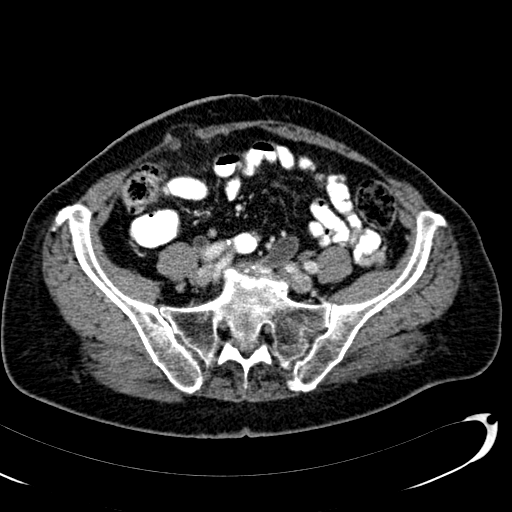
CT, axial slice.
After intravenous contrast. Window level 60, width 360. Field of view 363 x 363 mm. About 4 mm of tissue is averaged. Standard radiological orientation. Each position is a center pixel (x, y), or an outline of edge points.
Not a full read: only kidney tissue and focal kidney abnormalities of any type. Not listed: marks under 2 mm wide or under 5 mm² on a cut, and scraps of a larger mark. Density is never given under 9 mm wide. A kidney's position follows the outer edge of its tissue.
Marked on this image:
This slice is about 4 cm below the level of the kidneys and shows no kidney.